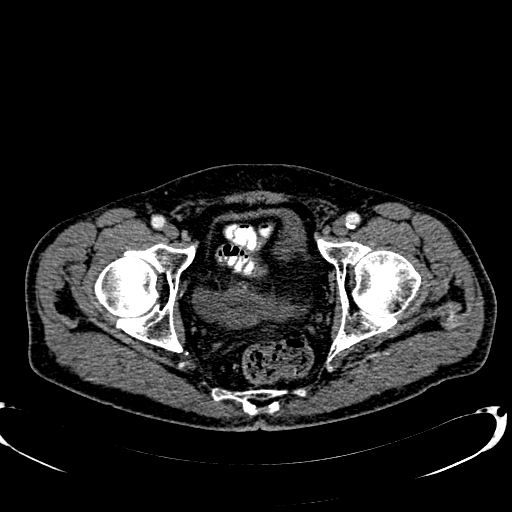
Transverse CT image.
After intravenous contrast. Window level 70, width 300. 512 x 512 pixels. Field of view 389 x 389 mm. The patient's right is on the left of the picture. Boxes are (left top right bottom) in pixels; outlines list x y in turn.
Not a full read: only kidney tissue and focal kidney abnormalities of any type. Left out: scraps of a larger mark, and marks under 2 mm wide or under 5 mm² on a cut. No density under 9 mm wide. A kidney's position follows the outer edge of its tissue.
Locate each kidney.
The slice lies below the level of the kidney, by roughly 16 cm; no kidney tissue is cut.
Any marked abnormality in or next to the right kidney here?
No.
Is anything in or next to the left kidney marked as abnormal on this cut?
No.